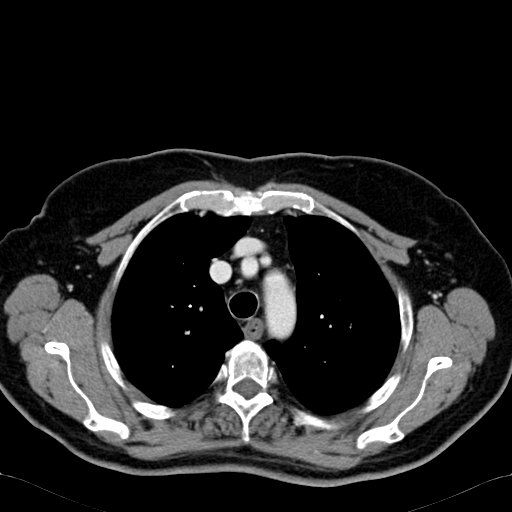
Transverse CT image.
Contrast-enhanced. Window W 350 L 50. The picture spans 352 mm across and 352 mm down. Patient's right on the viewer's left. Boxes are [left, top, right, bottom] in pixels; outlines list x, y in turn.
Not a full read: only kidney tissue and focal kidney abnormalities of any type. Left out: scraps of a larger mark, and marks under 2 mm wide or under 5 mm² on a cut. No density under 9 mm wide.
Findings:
This slice is about 21 cm above the level of the kidney and shows no kidney.